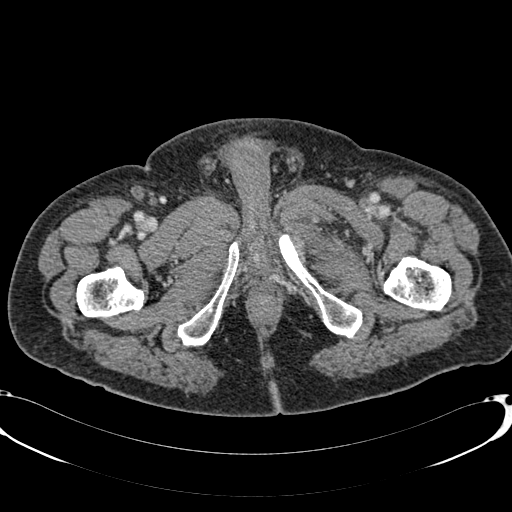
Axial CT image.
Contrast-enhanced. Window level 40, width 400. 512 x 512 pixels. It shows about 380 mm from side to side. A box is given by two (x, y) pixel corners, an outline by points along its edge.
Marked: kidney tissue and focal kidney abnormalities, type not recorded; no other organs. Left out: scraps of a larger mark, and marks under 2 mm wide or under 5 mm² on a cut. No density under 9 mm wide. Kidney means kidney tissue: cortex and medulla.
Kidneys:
This slice is roughly 23 cm below the level of the kidneys and shows no kidney.